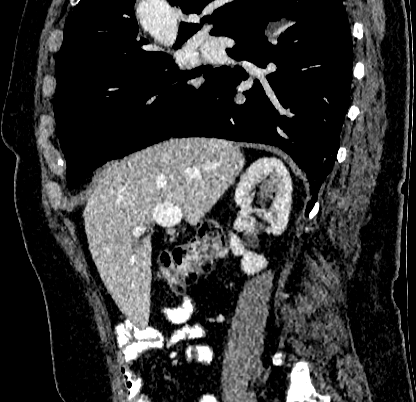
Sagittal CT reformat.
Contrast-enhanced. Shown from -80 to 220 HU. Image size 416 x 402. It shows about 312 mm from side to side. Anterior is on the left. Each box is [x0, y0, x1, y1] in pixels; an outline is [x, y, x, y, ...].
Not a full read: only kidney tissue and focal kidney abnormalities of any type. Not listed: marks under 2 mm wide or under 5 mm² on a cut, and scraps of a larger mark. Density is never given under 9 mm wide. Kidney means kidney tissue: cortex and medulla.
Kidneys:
Right kidney tissue: in two parts, outline [231, 232, 239, 238, 248, 251, 258, 255, 264, 255, 264, 259, 267, 262, 264, 268, 253, 274, 248, 274, 244, 272, 241, 259, 229, 248, 229, 234] and outline [265, 157, 276, 157, 281, 160, 290, 173, 292, 183, 289, 222, 281, 235, 272, 235, 267, 232, 269, 226, 265, 221, 263, 214, 270, 207, 271, 202, 259, 188, 257, 187, 254, 189, 252, 196, 252, 205, 250, 207, 242, 208, 237, 204, 235, 200, 235, 192, 246, 170, 257, 160].
No focal abnormality is recorded in the right kidney on this cut.